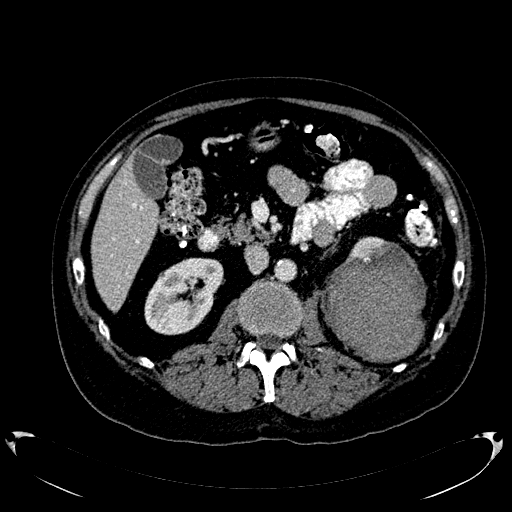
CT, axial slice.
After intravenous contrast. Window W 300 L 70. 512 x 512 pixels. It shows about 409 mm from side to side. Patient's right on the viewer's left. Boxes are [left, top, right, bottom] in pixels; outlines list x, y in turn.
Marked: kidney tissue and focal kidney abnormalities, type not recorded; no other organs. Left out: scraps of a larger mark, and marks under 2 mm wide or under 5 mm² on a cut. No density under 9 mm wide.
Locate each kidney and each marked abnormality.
Right kidney tissue: outline [193, 258, 217, 260, 222, 264, 223, 282, 213, 294, 212, 308, 202, 320, 202, 322, 196, 325, 193, 329, 189, 330, 188, 332, 174, 335, 166, 335, 155, 332, 152, 328, 149, 327, 145, 318, 146, 299, 148, 298, 151, 288, 154, 286, 156, 280, 165, 275, 165, 270, 173, 267, 175, 264, 181, 263, 183, 260]. Left kidney tissue: outline [366, 237, 377, 237, 386, 240, 386, 242, 372, 256, 372, 261, 370, 262, 364, 262, 361, 259, 356, 257, 349, 258, 349, 254, 351, 253, 354, 245, 359, 240].
Abnormality of the right kidney, anterolateral part, 7 x 4 mm, at [157, 270, 166, 279]. The left kidney has an abnormality of 98 x 84 mm, outline [388, 241, 392, 241, 400, 245, 405, 250, 413, 260, 417, 269, 424, 279, 425, 304, 424, 307, 421, 309, 423, 335, 421, 342, 415, 352, 406, 358, 397, 362, 369, 362, 362, 359, 352, 348, 349, 348, 344, 345, 343, 343, 345, 342, 335, 336, 331, 331, 324, 318, 323, 297, 325, 294, 326, 284, 330, 276, 334, 271, 342, 266, 347, 259, 351, 257, 357, 257, 365, 262, 369, 262, 372, 260, 372, 255, 377, 251, 380, 246]; attenuation near 55 HU, darker than the nearby kidney tissue (about 120 HU).
Impression: two marked abnormalities on this image, the largest 98 x 84 mm on the left.